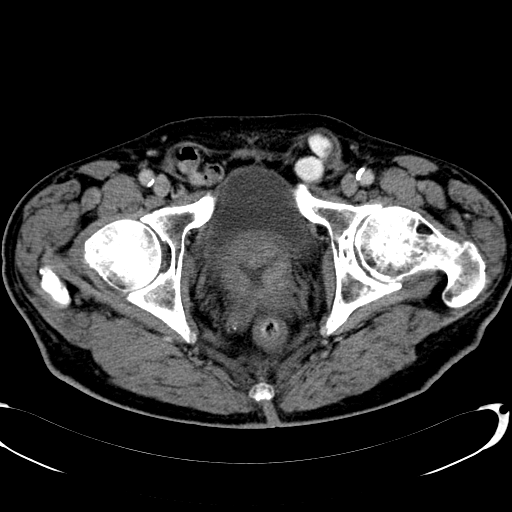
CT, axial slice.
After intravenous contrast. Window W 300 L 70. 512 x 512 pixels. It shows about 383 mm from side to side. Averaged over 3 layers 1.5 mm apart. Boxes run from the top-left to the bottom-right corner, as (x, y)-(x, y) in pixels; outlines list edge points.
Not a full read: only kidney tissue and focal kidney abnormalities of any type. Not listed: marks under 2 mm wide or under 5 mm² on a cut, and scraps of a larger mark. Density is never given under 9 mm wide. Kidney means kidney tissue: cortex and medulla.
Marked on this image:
No kidney is on this slice, which lies roughly 11 cm below the level of the kidneys.